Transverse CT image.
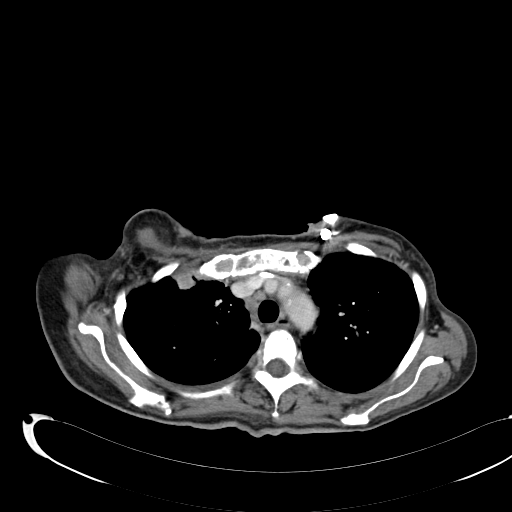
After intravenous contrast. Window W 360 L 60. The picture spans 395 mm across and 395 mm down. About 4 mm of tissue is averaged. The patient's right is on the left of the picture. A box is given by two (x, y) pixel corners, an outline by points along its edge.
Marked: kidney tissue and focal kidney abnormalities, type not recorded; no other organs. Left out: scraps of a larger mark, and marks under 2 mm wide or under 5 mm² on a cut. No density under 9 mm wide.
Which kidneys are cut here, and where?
No kidney is on this slice, which lies roughly 16 cm above the level of the kidneys.
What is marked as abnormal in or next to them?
None.